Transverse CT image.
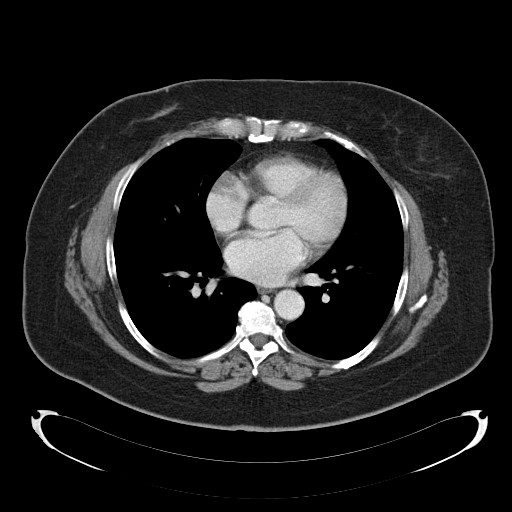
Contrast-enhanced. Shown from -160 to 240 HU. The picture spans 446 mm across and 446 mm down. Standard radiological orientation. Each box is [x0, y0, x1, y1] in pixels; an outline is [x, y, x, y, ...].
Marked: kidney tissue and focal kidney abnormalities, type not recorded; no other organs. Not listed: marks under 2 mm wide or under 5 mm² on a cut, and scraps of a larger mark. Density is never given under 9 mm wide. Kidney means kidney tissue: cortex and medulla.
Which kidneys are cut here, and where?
This slice is roughly 12 cm above the level of the kidneys and shows no kidney.
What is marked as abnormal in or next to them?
None.